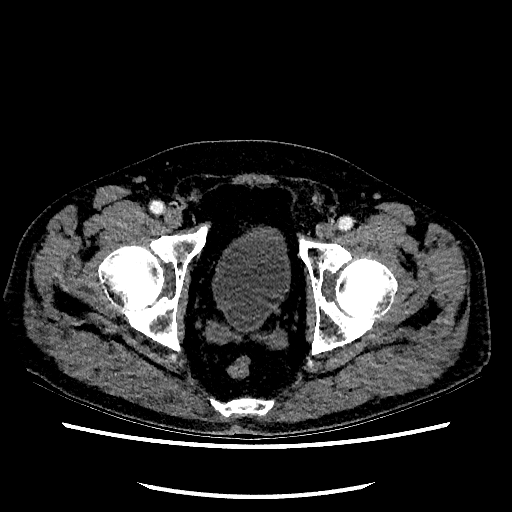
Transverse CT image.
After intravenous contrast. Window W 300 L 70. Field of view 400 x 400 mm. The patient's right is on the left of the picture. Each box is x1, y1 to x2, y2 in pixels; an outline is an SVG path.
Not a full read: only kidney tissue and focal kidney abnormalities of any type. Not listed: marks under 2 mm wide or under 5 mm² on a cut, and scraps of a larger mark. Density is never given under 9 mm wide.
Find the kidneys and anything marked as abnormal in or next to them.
No kidney is on this slice, which lies roughly 17 cm below the level of the kidneys.